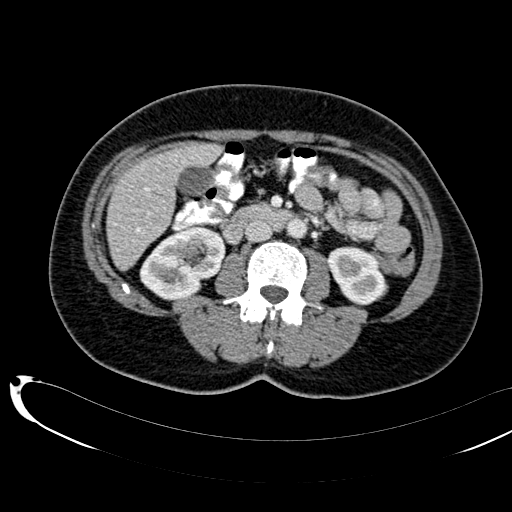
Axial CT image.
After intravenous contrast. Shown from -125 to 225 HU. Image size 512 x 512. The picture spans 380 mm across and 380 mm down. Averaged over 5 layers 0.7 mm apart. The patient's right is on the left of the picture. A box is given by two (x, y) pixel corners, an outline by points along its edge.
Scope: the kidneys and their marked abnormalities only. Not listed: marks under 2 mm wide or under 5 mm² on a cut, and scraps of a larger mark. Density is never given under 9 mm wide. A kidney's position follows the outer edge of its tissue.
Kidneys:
The right renal parenchyma is at (138, 226)-(227, 300). The left renal parenchyma is at (327, 246)-(388, 305), at the level of its lower pole.
No lesion is recorded in either kidney on this cut.